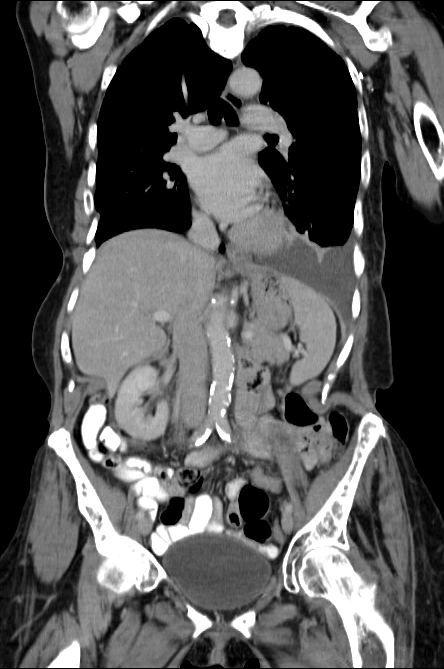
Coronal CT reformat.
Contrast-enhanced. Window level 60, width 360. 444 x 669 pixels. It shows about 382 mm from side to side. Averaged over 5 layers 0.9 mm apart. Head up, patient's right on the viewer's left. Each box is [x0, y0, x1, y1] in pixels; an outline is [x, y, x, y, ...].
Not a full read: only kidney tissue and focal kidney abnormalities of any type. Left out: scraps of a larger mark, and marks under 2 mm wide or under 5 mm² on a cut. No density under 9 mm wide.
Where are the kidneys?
Right kidney [113, 364, 171, 442]. No left kidney on this image.
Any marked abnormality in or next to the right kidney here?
No. No abnormality is recorded in the right kidney on this cut.
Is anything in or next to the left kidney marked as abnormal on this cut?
No.